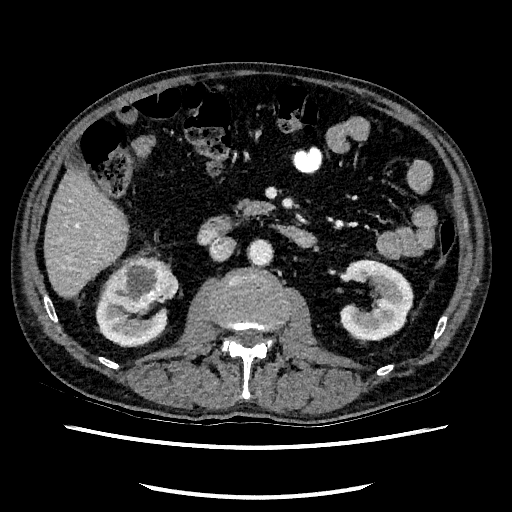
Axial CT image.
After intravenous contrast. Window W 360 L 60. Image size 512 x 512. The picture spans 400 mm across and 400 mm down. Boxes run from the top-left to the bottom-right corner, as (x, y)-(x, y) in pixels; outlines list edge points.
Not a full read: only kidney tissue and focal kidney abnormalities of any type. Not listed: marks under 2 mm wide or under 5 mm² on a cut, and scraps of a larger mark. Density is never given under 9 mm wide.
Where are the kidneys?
The right renal parenchyma is at (95, 255)-(180, 348). Left kidney (338, 258)-(415, 342).
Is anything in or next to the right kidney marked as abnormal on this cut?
Yes. The right kidney has an abnormality of 34 mm, anterior part, outline (135, 264) (143, 265) (148, 269) (153, 269) (155, 276) (157, 278) (157, 282) (154, 285) (154, 289) (149, 293) (144, 294) (138, 300) (134, 300) (128, 296) (119, 295) (116, 293) (116, 291) (124, 291) (125, 293) (130, 292) (126, 287) (128, 278) (127, 274) (131, 266); average density 30 HU, hypodense to the adjacent parenchyma (145 HU).
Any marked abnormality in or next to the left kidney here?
No. The left kidney shows no marked abnormality here.